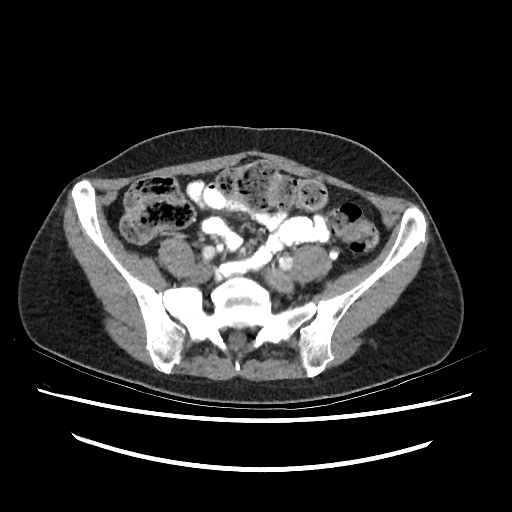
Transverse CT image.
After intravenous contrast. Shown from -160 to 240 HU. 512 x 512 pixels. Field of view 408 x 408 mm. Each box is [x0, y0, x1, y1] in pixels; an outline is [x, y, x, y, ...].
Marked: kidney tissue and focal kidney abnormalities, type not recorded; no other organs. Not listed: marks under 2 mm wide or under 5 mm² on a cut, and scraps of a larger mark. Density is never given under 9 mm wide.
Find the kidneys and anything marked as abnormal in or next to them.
This slice is roughly 8 cm below the level of the kidneys and shows no kidney.